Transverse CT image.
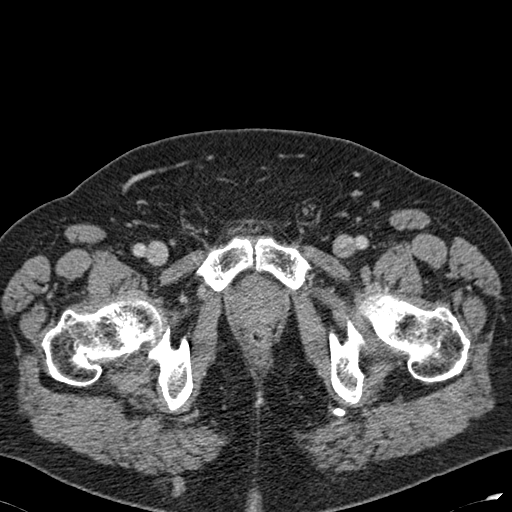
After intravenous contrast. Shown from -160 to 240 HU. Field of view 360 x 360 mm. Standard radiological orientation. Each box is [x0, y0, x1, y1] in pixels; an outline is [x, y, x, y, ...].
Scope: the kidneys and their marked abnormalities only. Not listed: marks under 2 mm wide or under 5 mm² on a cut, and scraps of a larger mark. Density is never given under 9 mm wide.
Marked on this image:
No kidney is on this slice, which lies about 21 cm below the level of the kidneys.